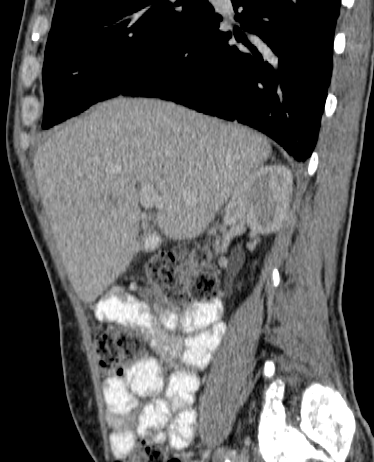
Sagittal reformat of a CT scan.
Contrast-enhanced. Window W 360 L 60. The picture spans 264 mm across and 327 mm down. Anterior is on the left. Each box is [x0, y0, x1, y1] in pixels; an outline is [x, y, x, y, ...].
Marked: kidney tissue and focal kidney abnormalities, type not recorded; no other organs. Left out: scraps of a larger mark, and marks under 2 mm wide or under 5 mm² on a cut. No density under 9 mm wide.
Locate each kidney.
Right kidney [220, 161, 295, 235].
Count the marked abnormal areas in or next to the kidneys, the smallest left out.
None.
No focal abnormality is marked in the right kidney on this image.